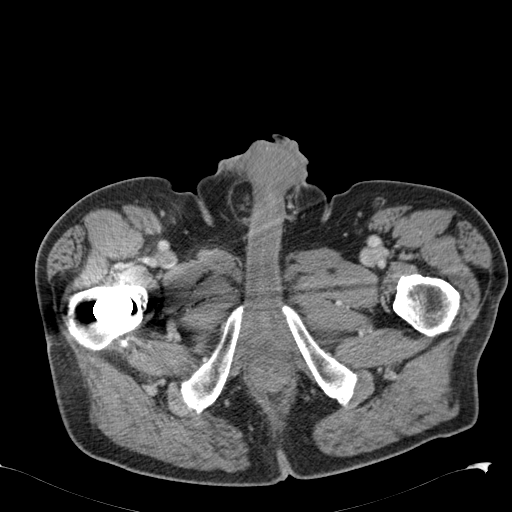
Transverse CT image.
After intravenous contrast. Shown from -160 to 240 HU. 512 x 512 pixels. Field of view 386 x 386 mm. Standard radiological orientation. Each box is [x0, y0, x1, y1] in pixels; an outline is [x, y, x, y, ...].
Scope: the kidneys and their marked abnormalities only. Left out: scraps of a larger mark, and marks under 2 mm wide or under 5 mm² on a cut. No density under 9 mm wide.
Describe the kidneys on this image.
The slice lies below the level of the kidney, by about 20 cm; no kidney tissue is cut.